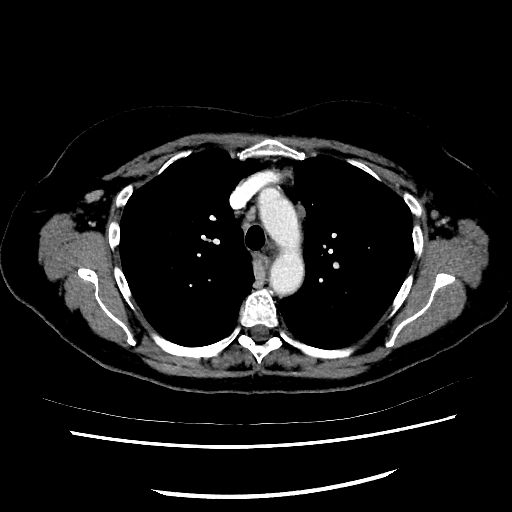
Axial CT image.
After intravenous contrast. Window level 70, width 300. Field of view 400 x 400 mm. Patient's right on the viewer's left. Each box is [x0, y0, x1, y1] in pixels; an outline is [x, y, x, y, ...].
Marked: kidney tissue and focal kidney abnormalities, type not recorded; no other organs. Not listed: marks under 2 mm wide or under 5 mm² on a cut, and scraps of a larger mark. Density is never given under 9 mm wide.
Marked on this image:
No kidney is on this slice, which lies about 17 cm above the level of the kidneys.